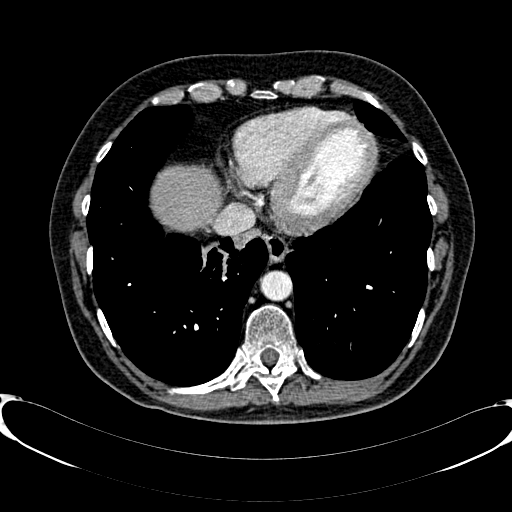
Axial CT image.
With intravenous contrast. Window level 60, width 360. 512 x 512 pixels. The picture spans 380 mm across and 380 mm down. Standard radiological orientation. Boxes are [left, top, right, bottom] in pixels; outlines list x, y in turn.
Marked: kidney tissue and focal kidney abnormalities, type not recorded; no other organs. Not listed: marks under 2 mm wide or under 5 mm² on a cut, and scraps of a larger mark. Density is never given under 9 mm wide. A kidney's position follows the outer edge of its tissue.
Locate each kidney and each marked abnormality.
The slice lies above the level of the kidneys, by about 9 cm; no kidney tissue is cut.